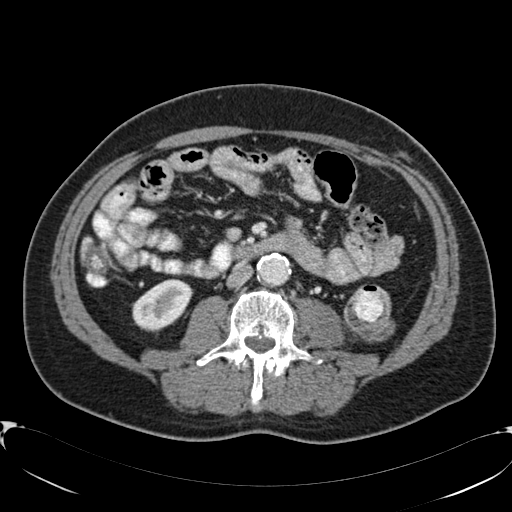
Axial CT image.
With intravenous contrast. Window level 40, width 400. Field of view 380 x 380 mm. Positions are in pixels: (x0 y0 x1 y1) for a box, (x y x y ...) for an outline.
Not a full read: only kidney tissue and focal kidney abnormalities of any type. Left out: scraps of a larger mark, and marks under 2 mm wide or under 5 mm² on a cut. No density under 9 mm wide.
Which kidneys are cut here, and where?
Right kidney tissue: outline (166 280 178 280 186 284 190 290 189 301 182 314 170 324 156 329 145 328 135 320 133 307 149 291 163 282 166 282); the slice crosses its lower pole. The left kidney is not seen on this cut.
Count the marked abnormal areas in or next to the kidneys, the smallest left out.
None.
The right kidney shows no marked abnormality here.